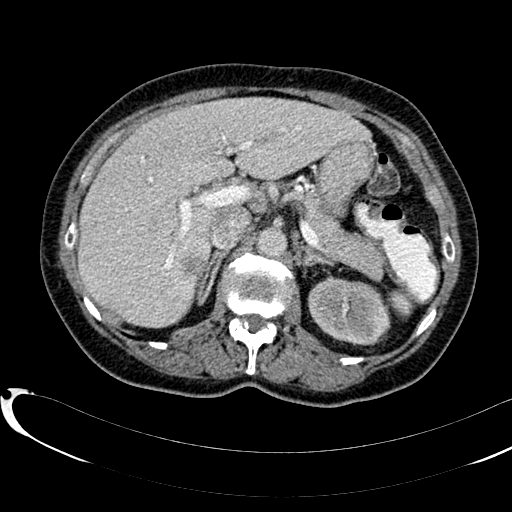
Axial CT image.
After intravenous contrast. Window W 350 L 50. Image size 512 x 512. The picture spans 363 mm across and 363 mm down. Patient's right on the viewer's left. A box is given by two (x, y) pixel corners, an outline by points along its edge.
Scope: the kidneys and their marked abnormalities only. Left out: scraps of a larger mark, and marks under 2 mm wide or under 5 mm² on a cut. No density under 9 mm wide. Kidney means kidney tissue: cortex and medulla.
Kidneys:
No right kidney on this image. The left renal parenchyma is at (307, 274)-(391, 348), at the level of its upper pole.
No focal abnormality is recorded in the left kidney on this cut.